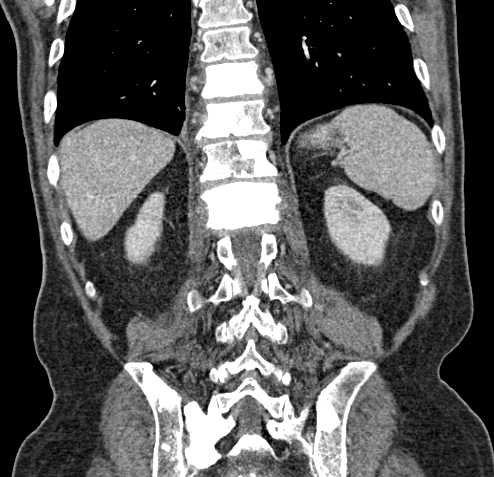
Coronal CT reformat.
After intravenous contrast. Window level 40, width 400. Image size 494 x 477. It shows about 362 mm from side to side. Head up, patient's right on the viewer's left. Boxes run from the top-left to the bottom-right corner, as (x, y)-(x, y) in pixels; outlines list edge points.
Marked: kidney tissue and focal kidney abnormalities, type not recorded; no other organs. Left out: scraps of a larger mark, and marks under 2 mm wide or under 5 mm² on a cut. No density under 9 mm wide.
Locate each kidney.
Right kidney tissue: outline (154, 194) (162, 195) (165, 199) (161, 219) (162, 228) (159, 232) (159, 237) (154, 245) (154, 250) (147, 254) (144, 254) (141, 257) (138, 257) (134, 261) (126, 256) (126, 232) (136, 223) (138, 215) (146, 201). Left kidney tissue: outline (336, 185) (346, 185) (354, 188) (383, 213) (389, 221) (391, 234) (386, 239) (384, 256) (379, 265) (368, 265) (366, 263) (355, 262) (350, 256) (341, 251) (339, 247) (331, 240) (325, 218) (324, 201) (325, 191) (328, 188).
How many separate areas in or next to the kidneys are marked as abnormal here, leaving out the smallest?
None.
No lesion is recorded in either kidney on this cut.